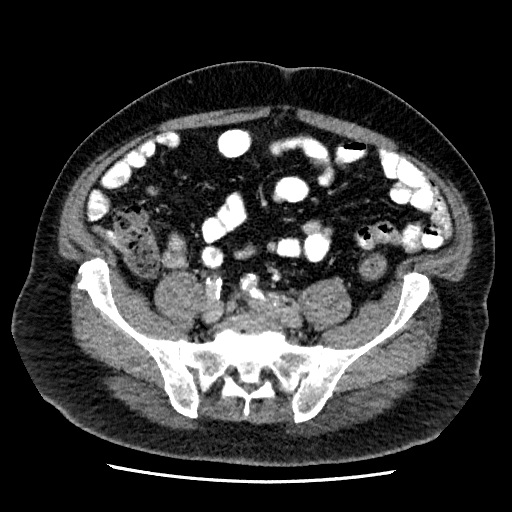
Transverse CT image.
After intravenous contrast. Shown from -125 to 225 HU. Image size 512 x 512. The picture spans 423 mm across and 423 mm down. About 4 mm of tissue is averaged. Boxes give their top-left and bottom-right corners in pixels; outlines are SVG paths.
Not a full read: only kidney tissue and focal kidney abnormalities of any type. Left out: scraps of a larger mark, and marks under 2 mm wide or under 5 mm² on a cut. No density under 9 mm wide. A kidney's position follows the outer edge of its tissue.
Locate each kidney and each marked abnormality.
This slice is about 4 cm below the level of the kidneys and shows no kidney.